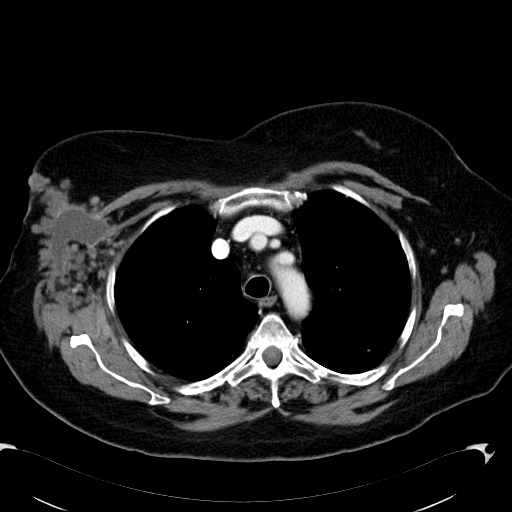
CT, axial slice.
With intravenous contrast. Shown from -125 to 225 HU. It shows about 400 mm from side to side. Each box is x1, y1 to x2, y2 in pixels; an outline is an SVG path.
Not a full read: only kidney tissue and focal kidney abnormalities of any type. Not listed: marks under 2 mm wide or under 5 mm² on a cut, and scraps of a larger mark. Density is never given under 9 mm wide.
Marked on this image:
No kidney is on this slice, which lies roughly 19 cm above the level of the kidneys.